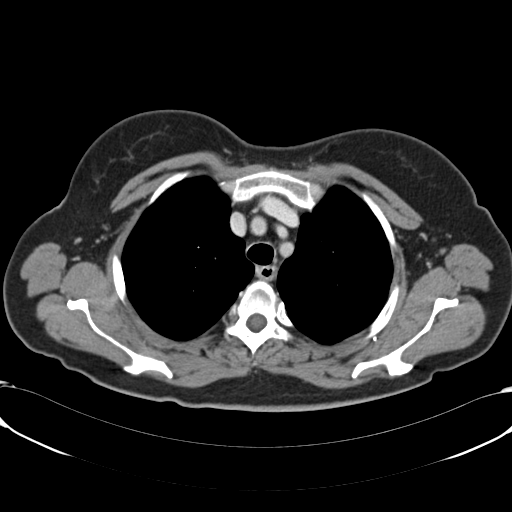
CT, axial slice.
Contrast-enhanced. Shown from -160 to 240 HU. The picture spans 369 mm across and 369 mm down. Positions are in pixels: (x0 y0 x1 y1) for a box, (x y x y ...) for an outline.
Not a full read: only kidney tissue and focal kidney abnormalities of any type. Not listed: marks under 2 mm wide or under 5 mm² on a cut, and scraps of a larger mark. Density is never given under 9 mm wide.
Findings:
This slice is about 20 cm above the level of the kidneys and shows no kidney.